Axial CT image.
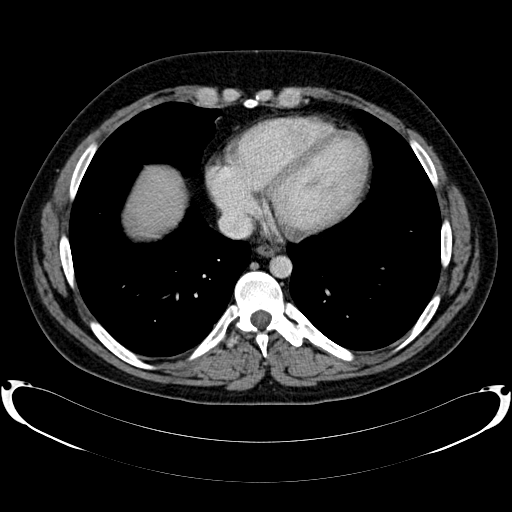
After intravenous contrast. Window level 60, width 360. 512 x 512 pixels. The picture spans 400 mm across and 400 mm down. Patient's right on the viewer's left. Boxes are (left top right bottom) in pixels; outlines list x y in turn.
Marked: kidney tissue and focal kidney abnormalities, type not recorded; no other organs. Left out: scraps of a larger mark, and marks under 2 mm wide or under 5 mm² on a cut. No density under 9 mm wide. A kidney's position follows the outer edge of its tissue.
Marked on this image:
The slice lies above the level of the kidneys, by roughly 9 cm; no kidney tissue is cut.